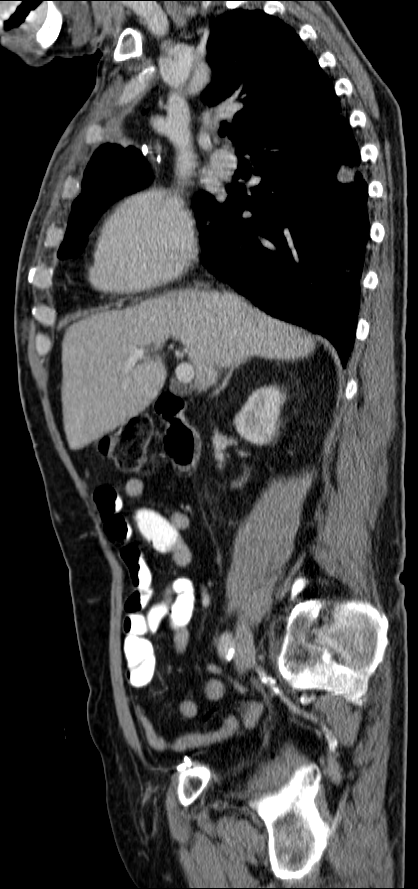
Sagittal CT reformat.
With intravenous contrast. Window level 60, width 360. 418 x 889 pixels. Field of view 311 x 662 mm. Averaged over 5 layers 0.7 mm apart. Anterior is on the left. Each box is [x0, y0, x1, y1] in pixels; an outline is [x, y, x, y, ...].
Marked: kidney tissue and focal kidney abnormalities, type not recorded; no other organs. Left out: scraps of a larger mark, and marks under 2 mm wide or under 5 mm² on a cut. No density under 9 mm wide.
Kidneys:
The right renal parenchyma is at [232, 383, 286, 447].
The right kidney shows no marked lesion here.